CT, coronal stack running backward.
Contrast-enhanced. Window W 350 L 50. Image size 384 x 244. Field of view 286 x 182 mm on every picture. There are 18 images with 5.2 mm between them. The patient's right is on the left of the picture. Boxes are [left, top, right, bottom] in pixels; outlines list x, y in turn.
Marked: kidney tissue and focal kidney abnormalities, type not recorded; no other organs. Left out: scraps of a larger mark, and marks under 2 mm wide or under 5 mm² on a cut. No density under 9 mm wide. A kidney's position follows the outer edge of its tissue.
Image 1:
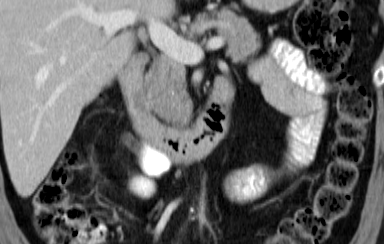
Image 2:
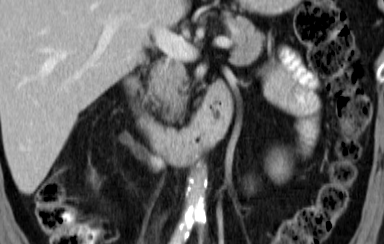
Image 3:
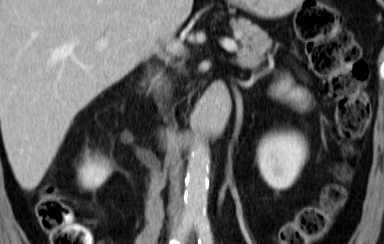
Left kidney: first seen on image 2. The right kidney comes into view on image 3. Images 1 to 3: no focal lesion recorded.
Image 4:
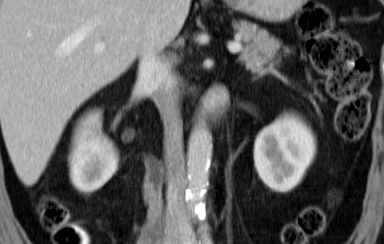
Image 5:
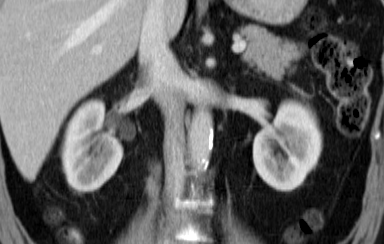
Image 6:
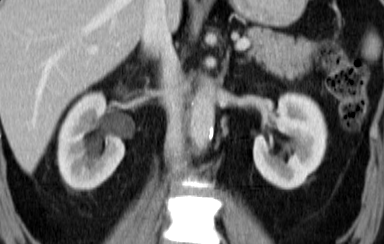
On image 4, right kidney [68, 109, 119, 196] and left kidney [252, 113, 318, 193]. Images 4 to 6: no focal lesion recorded.
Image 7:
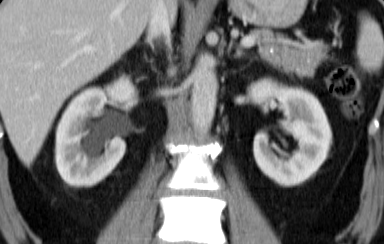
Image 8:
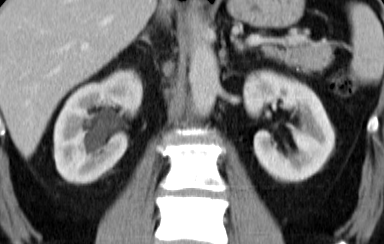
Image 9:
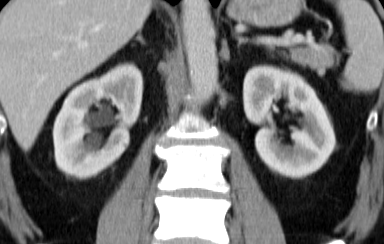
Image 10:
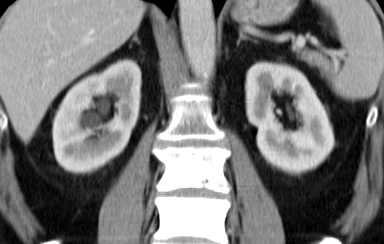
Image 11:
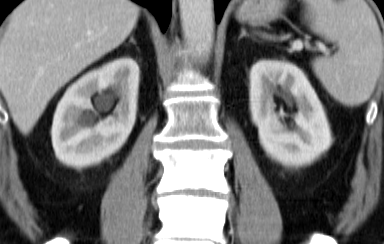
On image 11, right kidney [49, 54, 142, 171] and left kidney [247, 58, 334, 169]. Images 7 to 11: no focal lesion recorded.
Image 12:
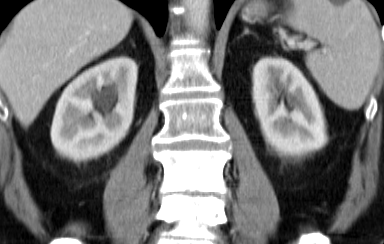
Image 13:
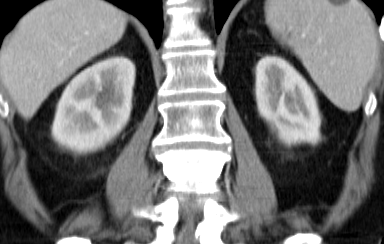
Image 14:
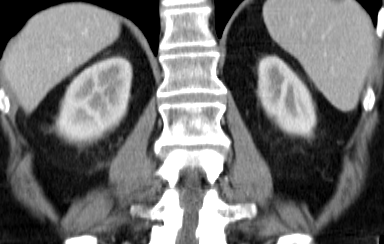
Image 13: right kidney [50, 54, 138, 155] and left kidney [254, 53, 323, 147]. Images 12 to 14: no focal lesion recorded.
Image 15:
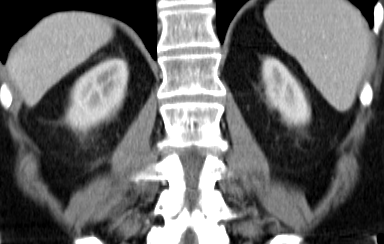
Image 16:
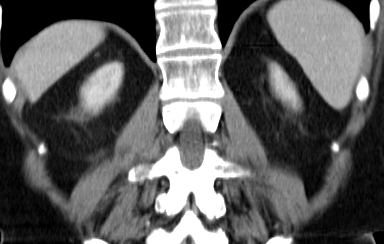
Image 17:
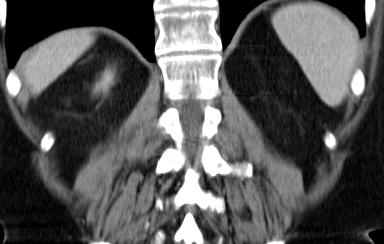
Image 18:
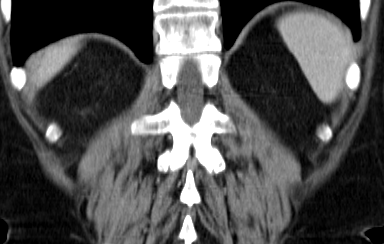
On image 15, right kidney [64, 55, 130, 137] and left kidney [260, 55, 313, 129]. No focal lesion is marked on images 15 to 18. Left kidney: last seen on image 16. The right kidney ends on image 16.
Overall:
Right kidney: about 12 cm long, about 170 mL of kidney tissue, no marked focal lesions.
Left kidney: about 12 cm long, about 170 mL of kidney tissue, no marked focal lesions.